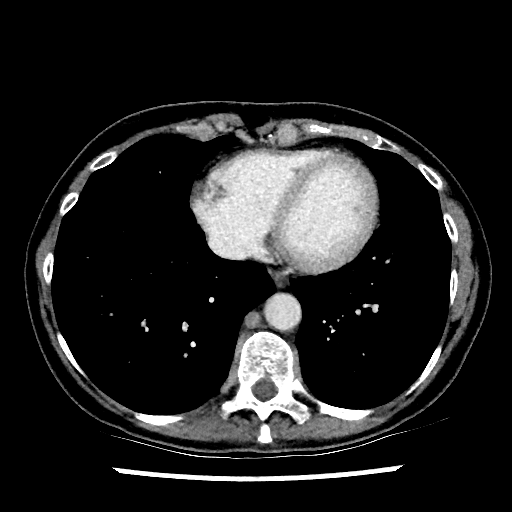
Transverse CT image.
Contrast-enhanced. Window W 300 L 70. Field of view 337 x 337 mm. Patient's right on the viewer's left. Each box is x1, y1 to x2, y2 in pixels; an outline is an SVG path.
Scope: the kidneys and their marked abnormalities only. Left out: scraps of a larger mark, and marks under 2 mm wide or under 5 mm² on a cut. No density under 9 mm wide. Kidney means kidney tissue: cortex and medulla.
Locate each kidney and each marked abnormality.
This slice is roughly 6 cm above the level of the kidneys and shows no kidney.